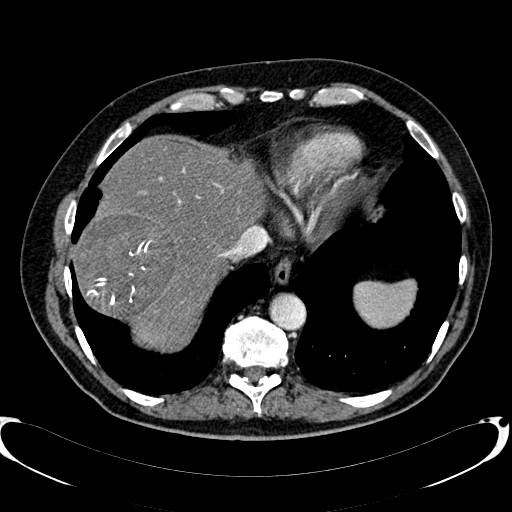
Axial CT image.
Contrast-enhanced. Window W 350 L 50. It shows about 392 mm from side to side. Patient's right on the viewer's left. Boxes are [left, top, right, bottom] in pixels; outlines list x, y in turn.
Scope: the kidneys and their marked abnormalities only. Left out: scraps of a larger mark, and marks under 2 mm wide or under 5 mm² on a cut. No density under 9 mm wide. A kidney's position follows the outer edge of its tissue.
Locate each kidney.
This slice is roughly 5 cm above the level of the kidneys and shows no kidney.
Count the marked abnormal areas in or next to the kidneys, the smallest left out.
None.